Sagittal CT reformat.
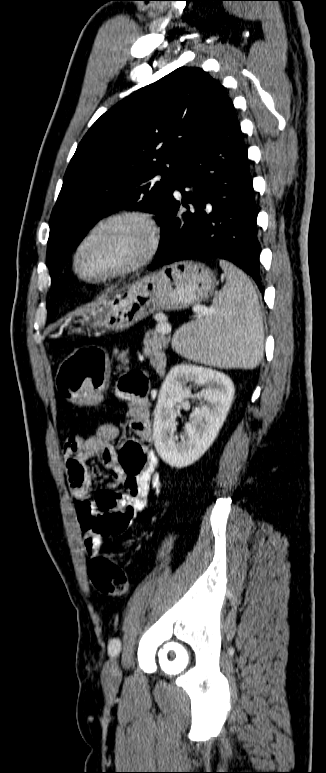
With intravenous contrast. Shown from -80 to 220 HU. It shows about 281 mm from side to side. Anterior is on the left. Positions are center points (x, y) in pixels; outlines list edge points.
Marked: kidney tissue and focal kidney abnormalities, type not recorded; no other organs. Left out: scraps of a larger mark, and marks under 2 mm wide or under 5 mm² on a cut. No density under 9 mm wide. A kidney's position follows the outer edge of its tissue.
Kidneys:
Left kidney tissue: outline (181, 364) (193, 364) (195, 366) (208, 367) (224, 373) (232, 381) (235, 387) (235, 395) (227, 418) (225, 419) (222, 427) (218, 432) (215, 441) (207, 450) (206, 453) (193, 465) (189, 465) (185, 468) (172, 468) (160, 458) (153, 444) (153, 416) (155, 413) (160, 388) (172, 369).
No focal abnormality is recorded in the left kidney on this cut.